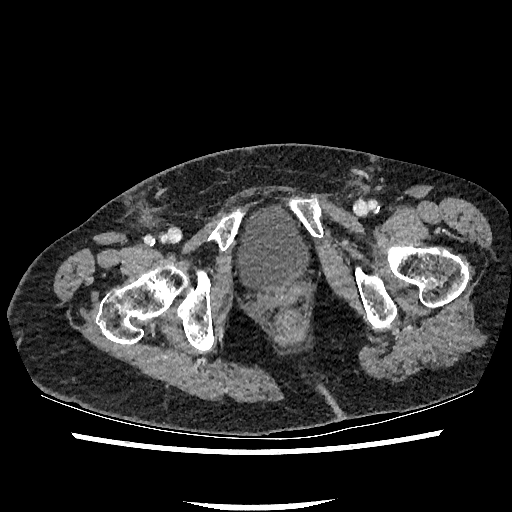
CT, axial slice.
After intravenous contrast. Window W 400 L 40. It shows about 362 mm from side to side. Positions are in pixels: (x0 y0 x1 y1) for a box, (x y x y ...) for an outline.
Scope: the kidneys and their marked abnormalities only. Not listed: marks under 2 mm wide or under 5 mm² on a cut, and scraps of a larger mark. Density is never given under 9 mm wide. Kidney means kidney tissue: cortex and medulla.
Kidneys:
This slice is about 17 cm below the level of the kidneys and shows no kidney.